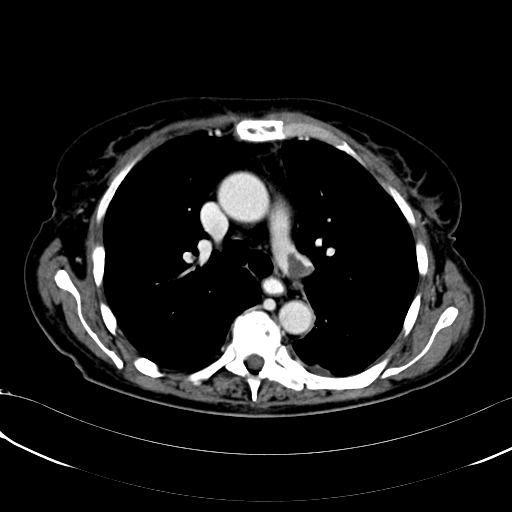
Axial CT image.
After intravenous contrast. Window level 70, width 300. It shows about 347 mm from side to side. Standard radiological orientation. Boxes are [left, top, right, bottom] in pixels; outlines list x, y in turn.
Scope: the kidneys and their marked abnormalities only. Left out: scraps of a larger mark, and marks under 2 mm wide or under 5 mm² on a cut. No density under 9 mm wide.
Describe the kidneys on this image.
This slice is about 13 cm above the level of the kidneys and shows no kidney.